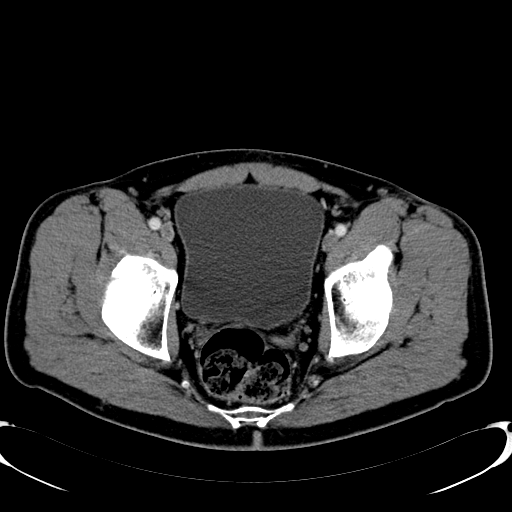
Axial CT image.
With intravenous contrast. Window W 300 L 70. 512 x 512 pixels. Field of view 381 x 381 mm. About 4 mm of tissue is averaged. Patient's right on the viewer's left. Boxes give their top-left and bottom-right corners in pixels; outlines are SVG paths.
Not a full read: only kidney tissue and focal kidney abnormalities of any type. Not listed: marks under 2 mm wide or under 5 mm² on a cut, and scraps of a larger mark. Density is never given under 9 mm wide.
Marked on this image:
This slice is roughly 18 cm below the level of the kidneys and shows no kidney.